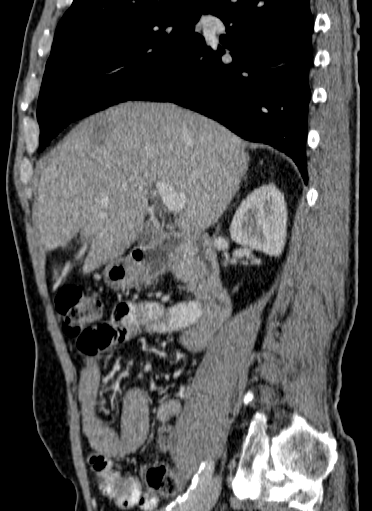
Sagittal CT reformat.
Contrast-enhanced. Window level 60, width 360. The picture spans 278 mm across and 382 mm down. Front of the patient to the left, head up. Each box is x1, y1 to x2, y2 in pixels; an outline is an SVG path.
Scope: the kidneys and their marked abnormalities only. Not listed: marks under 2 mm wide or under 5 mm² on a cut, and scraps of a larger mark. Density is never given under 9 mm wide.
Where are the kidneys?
The right renal parenchyma is at x1=228 y1=182 x2=290 y2=261.
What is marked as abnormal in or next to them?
The right kidney shows no marked lesion here.